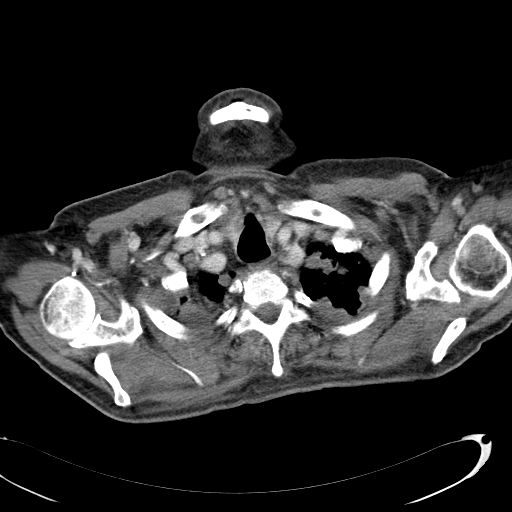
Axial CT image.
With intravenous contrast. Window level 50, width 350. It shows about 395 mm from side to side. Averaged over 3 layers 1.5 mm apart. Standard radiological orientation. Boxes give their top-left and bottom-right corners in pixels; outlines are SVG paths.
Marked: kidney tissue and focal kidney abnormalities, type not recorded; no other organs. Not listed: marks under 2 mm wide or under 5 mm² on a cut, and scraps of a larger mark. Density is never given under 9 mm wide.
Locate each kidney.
The slice lies above the level of the kidneys, by about 24 cm; no kidney tissue is cut.
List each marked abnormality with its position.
None.